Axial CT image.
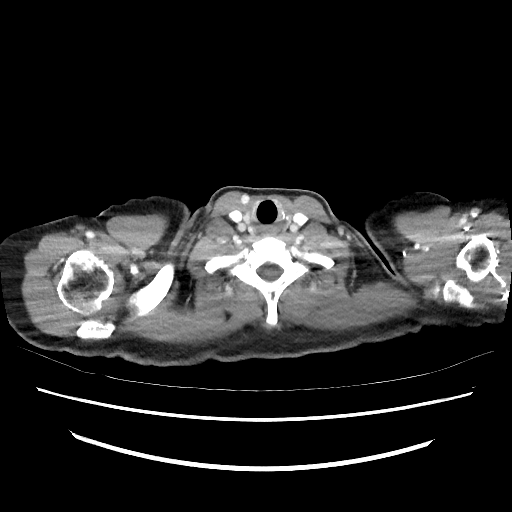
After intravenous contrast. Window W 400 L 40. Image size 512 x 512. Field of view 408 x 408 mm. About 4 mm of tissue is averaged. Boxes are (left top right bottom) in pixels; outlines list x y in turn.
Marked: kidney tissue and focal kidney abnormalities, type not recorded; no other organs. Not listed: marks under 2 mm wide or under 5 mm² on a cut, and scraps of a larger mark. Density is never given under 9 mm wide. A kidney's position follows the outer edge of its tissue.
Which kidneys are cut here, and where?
This slice is about 27 cm above the level of the kidneys and shows no kidney.
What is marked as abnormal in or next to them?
None.